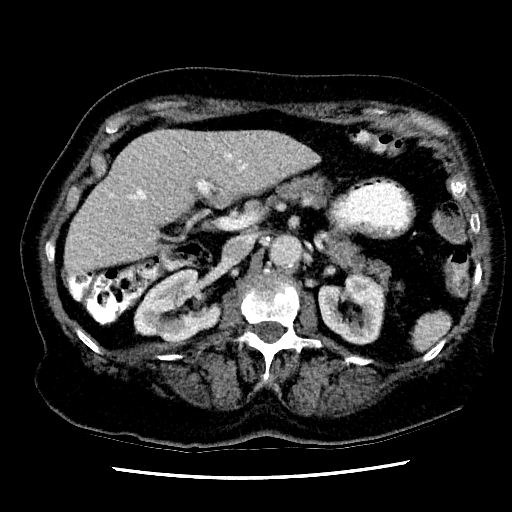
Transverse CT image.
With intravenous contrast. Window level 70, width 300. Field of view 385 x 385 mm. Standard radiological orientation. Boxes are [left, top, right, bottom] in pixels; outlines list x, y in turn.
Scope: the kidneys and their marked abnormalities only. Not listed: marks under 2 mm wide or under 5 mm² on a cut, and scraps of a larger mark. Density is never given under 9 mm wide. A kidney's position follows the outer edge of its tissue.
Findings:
The right renal parenchyma is at [133, 268, 222, 345], cut through its mid portion. Left kidney tissue: [317, 273, 386, 347].
No lesion is recorded in either kidney on this cut.